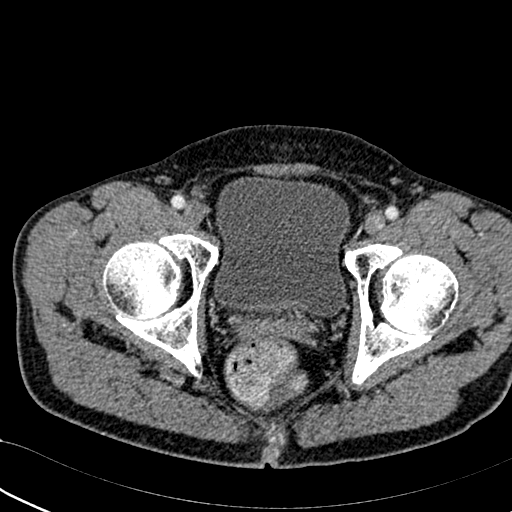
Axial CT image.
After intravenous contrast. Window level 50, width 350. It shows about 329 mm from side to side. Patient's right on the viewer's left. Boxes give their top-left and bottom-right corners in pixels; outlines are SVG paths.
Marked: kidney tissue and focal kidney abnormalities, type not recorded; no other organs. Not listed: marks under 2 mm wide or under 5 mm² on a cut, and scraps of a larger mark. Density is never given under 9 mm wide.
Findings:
This slice is about 18 cm below the level of the kidney and shows no kidney.